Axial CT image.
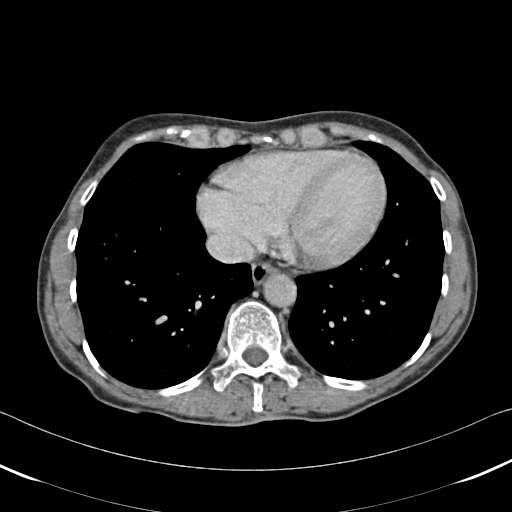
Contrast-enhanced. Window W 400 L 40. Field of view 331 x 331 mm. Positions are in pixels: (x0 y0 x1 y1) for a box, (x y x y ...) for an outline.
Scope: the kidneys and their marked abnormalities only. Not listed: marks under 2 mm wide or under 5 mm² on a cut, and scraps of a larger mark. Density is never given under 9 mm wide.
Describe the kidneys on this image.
No kidney is on this slice, which lies about 7 cm above the level of the kidneys.